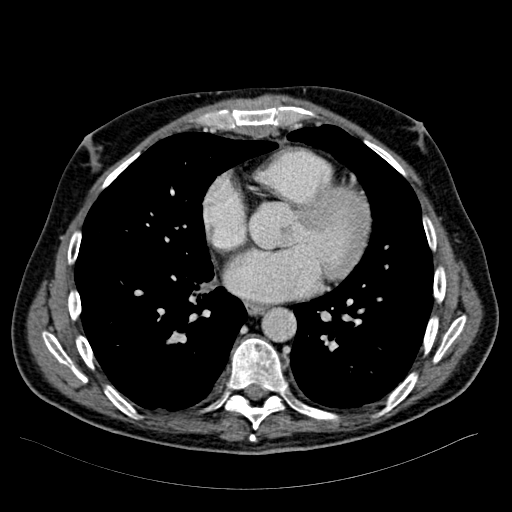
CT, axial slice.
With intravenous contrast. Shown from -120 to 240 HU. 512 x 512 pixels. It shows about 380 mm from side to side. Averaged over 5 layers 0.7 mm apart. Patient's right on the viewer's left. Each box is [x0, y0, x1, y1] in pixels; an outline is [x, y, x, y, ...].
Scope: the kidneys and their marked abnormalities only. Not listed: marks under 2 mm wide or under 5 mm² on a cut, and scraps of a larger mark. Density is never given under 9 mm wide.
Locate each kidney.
The slice lies above the level of the kidneys, by roughly 11 cm; no kidney tissue is cut.
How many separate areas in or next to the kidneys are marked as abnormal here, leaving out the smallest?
None.